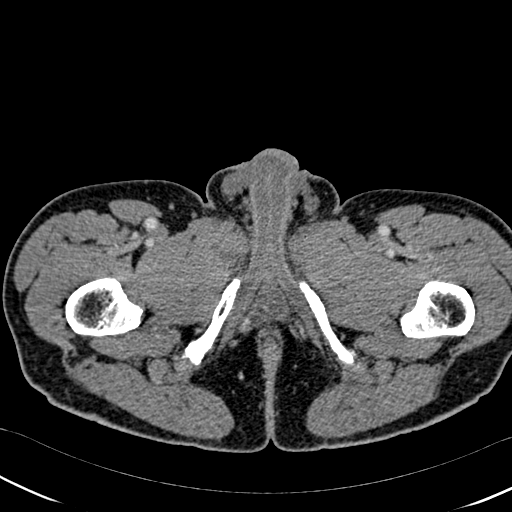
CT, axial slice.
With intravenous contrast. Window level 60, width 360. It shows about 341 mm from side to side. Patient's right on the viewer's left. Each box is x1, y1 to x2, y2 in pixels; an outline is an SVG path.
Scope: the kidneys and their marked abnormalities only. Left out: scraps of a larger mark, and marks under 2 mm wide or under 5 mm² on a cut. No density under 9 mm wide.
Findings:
The slice lies below the level of the kidneys, by roughly 25 cm; no kidney tissue is cut.